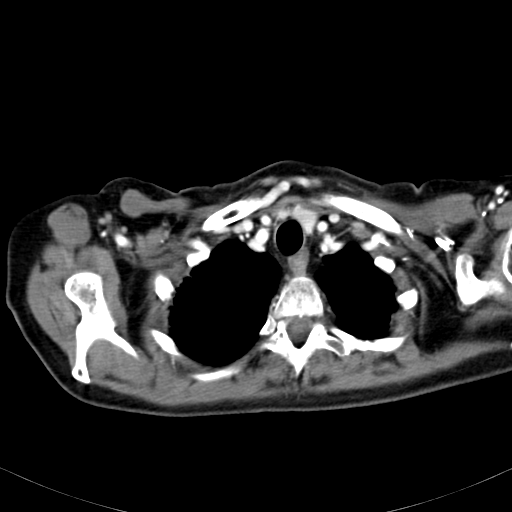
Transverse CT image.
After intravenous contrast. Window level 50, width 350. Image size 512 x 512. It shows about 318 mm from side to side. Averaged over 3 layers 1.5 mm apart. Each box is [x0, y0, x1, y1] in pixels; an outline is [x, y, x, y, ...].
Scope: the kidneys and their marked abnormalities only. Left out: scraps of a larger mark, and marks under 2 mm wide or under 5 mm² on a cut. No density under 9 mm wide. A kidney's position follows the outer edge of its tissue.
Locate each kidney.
No kidney is on this slice, which lies roughly 23 cm above the level of the kidneys.
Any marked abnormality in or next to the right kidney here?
No.
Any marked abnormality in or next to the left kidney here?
No.